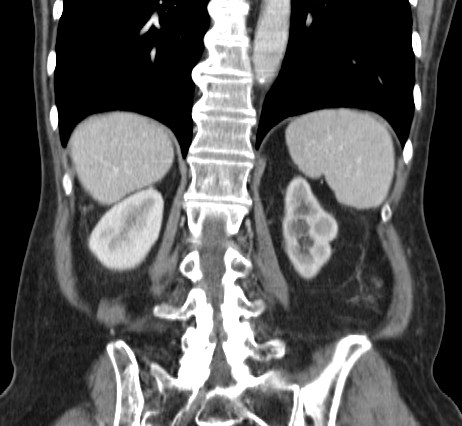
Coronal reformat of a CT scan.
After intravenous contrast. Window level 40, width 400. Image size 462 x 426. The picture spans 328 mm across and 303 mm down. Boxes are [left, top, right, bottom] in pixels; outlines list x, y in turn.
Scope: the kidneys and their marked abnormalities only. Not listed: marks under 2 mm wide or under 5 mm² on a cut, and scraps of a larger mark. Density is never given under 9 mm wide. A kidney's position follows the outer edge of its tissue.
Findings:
Right kidney tissue: outline [150, 188, 154, 188, 162, 196, 164, 203, 164, 213, 161, 223, 161, 229, 156, 242, 145, 255, 141, 263, 134, 267, 115, 268, 104, 266, 89, 247, 89, 242, 94, 230, 110, 209, 128, 197]. Left kidney tissue: outline [295, 175, 301, 175, 303, 177, 319, 203, 330, 215, 333, 216, 337, 224, 337, 234, 329, 244, 331, 247, 331, 255, 324, 262, 317, 275, 313, 278, 304, 278, 299, 275, 288, 258, 288, 248, 284, 240, 283, 223, 286, 211, 287, 191].
No focal abnormality is recorded in either kidney on this cut.